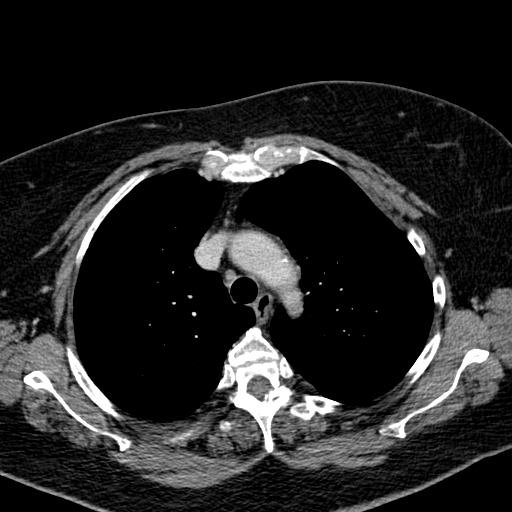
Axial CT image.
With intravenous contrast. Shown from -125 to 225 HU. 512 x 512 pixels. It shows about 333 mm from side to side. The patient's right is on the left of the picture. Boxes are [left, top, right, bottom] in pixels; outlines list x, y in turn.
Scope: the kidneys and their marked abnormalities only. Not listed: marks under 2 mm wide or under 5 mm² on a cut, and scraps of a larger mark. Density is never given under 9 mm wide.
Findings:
No kidney is on this slice, which lies roughly 19 cm above the level of the kidneys.